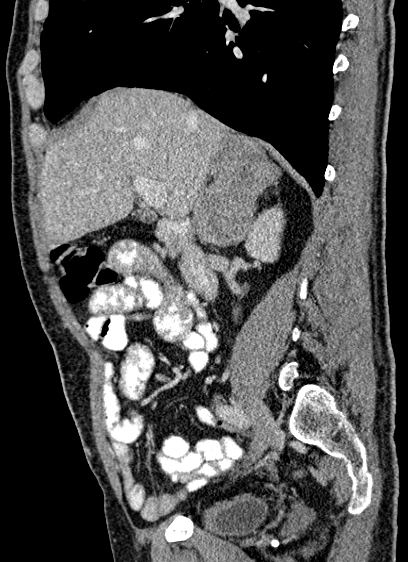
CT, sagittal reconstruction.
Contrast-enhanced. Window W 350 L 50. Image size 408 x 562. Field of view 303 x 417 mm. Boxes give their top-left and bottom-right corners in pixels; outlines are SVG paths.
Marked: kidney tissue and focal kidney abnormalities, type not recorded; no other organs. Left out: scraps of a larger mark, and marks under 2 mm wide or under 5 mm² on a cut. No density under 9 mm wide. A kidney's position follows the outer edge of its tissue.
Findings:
Right kidney tissue: outline M273 208L280 210L284 217V225L282 233L277 240L278 247L276 259L273 262H265L251 256L245 247V241L255 223L263 213Z.
No abnormality is recorded in the right kidney on this cut.